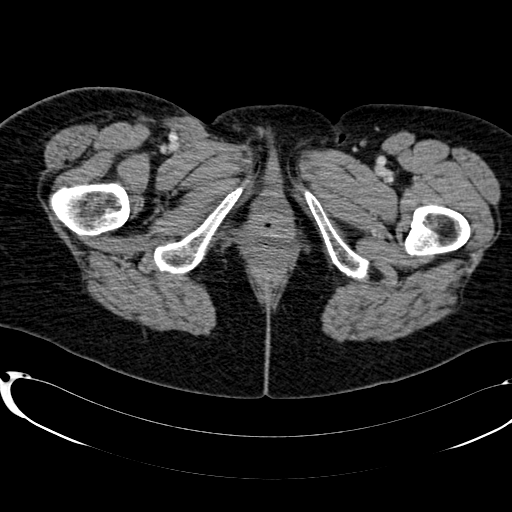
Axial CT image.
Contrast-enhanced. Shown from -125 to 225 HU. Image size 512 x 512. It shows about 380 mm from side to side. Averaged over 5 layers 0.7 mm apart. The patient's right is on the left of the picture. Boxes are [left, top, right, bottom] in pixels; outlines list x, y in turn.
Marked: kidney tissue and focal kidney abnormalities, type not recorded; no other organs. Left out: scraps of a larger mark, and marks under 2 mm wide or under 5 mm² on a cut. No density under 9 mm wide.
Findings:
No kidney is on this slice, which lies about 19 cm below the level of the kidneys.